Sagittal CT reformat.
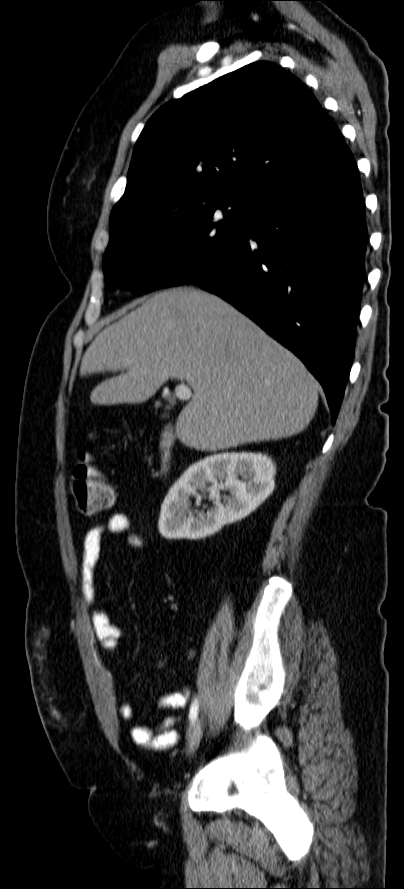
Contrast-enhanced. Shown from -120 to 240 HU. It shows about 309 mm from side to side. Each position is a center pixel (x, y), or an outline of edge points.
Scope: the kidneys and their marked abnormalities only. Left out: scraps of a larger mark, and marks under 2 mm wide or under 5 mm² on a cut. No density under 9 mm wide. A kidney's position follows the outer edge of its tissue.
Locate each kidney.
Right kidney tissue: outline (221, 453) (259, 453) (268, 455) (273, 461) (275, 469) (275, 486) (270, 497) (247, 517) (241, 521) (237, 521) (235, 523) (226, 525) (214, 535) (198, 540) (179, 539) (175, 541) (171, 541) (163, 537) (160, 533) (158, 519) (167, 493) (182, 474) (192, 464) (208, 456).
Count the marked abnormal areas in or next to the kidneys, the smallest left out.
None.
No lesion is recorded in the right kidney on this cut.